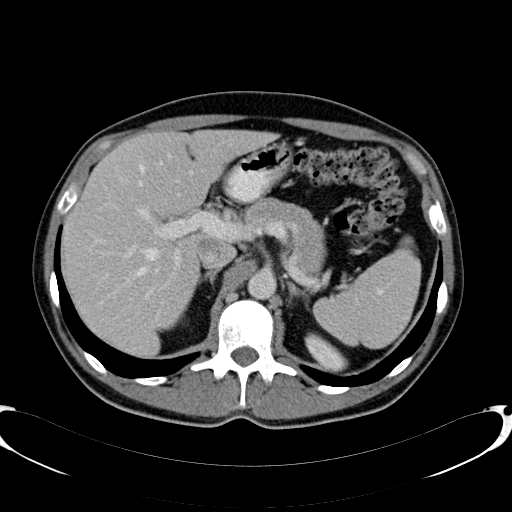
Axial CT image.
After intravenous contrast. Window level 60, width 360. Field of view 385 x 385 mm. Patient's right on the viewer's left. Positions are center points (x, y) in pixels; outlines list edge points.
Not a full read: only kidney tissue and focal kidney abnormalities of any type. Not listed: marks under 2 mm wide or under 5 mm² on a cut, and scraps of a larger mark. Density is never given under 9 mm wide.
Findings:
This cut lies at the very end of the right kidney. Left kidney tissue: outline (309, 335) (317, 335) (323, 338) (333, 346) (339, 353) (346, 357) (347, 363) (346, 366) (344, 367) (344, 369) (339, 372) (335, 372) (329, 371) (327, 368) (322, 366) (309, 353) (307, 349) (306, 338), cut through its upper pole.
No focal abnormality is recorded in the left kidney on this cut.